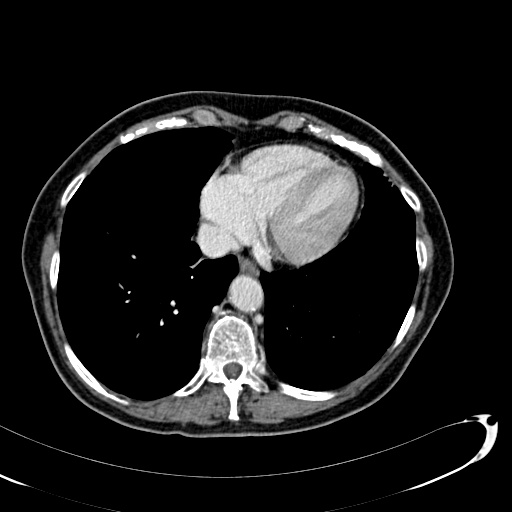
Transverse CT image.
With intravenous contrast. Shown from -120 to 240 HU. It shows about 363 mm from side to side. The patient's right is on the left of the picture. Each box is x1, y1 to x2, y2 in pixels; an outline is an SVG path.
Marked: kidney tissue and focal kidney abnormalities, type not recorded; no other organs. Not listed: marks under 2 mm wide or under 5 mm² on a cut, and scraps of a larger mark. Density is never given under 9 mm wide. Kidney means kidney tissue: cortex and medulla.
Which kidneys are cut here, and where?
This slice is roughly 6 cm above the level of the kidneys and shows no kidney.
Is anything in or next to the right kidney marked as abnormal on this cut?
No.
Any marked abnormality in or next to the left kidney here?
No.